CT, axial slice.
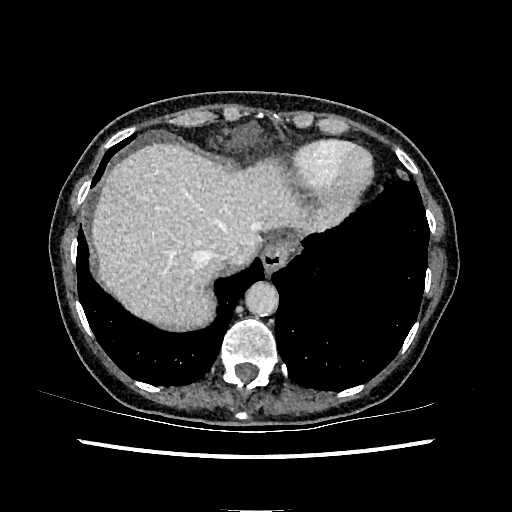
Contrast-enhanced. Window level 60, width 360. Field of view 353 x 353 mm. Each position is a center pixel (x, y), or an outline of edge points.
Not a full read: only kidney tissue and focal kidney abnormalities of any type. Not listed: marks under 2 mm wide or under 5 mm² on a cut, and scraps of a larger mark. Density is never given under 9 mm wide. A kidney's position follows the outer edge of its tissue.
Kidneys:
This slice is roughly 4 cm above the level of the kidneys and shows no kidney.